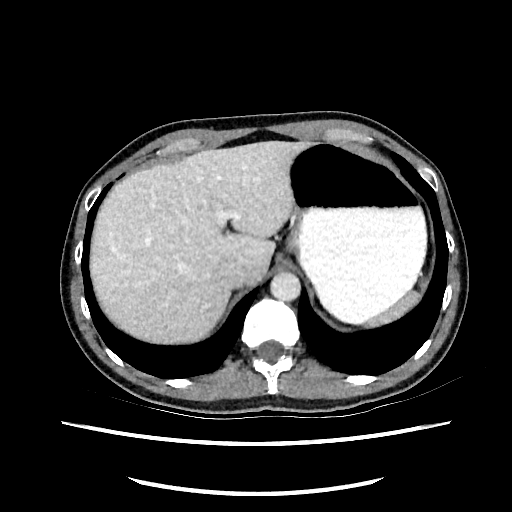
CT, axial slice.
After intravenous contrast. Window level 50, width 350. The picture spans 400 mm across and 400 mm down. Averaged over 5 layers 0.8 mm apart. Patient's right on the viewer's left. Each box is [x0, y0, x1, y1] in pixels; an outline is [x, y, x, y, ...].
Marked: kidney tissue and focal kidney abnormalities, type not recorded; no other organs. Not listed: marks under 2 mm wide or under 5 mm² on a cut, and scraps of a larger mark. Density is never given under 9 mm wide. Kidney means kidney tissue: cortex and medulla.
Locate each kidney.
This slice is roughly 3 cm above the level of the kidneys and shows no kidney.
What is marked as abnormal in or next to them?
None.